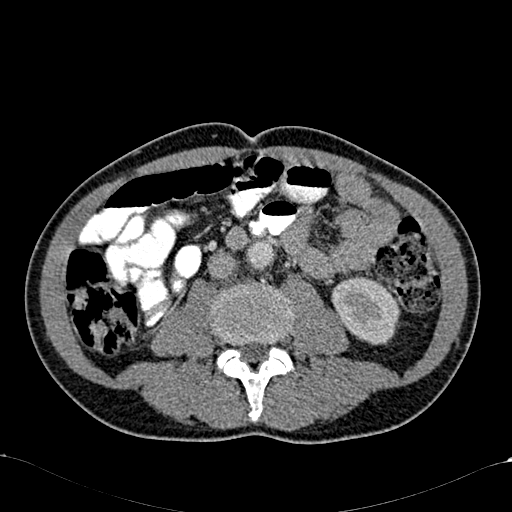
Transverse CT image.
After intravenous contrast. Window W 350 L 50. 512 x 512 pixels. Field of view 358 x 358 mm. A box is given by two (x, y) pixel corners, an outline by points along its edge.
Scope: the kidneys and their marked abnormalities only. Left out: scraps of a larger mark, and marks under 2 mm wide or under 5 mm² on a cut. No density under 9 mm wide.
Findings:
The right kidney is not seen on this cut. Left kidney tissue: outline (355, 277) (362, 277) (363, 279) (373, 280) (374, 282) (380, 283) (389, 290) (390, 294) (398, 302) (400, 310) (399, 322) (396, 326) (395, 335) (388, 343) (380, 343) (379, 345) (375, 345) (374, 343) (369, 343) (365, 340) (356, 338) (346, 328) (342, 318) (336, 312) (336, 308) (333, 305) (332, 300) (333, 289) (343, 280) (354, 279), cut through its lower pole.
No focal abnormality is marked in the left kidney on this image.